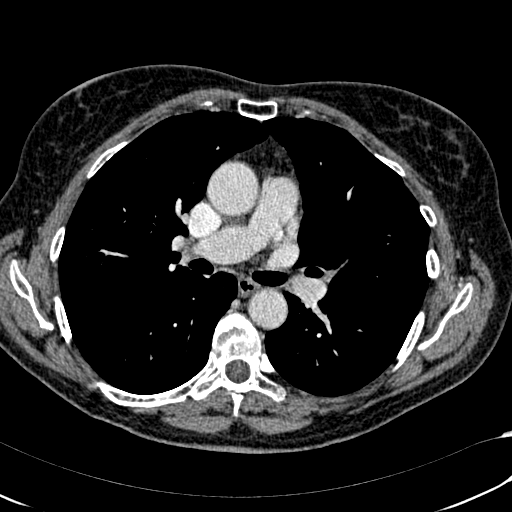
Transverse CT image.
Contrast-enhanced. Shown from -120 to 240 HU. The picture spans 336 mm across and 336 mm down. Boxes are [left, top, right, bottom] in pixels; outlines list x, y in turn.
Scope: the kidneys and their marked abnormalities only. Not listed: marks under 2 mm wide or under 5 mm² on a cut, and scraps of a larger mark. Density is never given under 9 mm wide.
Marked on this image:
This slice is about 15 cm above the level of the kidneys and shows no kidney.